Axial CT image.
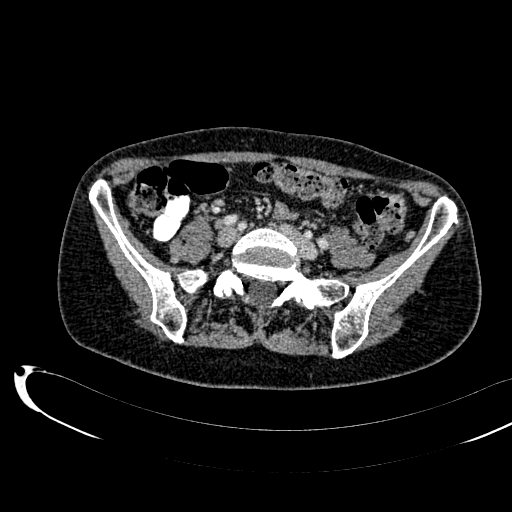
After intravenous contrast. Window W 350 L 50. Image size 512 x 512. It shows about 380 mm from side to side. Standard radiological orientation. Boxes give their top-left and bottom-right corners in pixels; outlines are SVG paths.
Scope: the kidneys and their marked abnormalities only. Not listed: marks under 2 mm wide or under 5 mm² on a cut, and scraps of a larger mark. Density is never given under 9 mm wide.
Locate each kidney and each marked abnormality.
The slice lies below the level of the kidneys, by about 7 cm; no kidney tissue is cut.